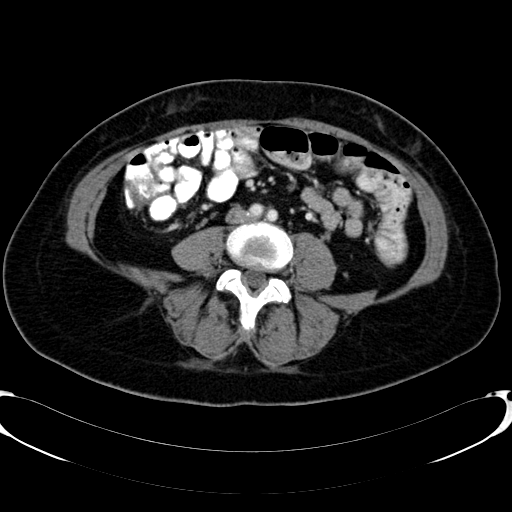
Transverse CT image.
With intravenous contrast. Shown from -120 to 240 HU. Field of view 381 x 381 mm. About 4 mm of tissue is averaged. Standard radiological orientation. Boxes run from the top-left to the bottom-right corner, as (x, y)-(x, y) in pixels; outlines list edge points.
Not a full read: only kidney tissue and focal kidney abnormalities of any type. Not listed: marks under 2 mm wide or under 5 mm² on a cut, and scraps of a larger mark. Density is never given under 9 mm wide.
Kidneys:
No kidney is on this slice, which lies less than 3 cm below the level of the kidneys.